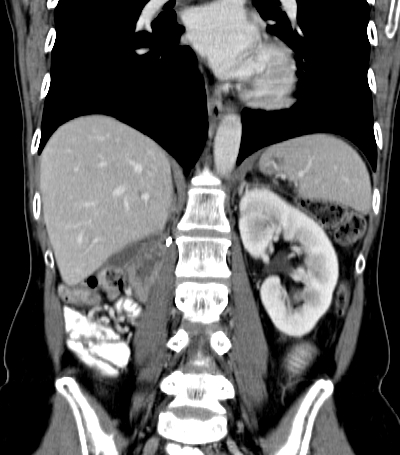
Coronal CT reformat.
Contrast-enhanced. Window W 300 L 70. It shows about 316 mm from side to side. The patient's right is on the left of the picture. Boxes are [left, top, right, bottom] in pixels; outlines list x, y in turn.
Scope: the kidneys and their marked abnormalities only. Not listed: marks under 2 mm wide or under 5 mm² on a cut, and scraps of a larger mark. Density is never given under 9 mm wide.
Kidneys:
The right renal fossa holds no kidney. The left renal parenchyma is at [237, 187, 340, 338].
No focal abnormality is marked in the left kidney on this image.